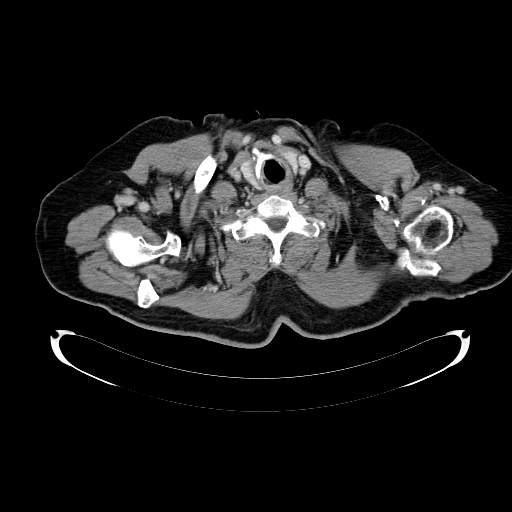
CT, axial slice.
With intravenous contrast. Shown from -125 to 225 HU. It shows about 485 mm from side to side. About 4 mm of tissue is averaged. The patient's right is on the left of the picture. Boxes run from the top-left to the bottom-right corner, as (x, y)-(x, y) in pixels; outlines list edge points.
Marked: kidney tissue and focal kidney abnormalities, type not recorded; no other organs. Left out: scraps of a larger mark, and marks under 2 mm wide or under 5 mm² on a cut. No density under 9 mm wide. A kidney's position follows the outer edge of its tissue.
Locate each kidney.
The slice lies above the level of the kidneys, by roughly 27 cm; no kidney tissue is cut.
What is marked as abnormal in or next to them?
None.